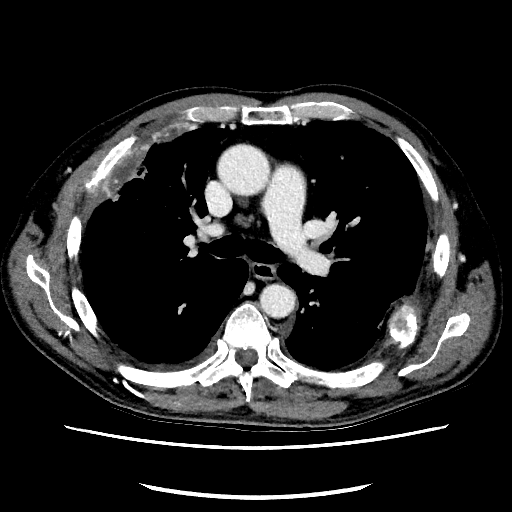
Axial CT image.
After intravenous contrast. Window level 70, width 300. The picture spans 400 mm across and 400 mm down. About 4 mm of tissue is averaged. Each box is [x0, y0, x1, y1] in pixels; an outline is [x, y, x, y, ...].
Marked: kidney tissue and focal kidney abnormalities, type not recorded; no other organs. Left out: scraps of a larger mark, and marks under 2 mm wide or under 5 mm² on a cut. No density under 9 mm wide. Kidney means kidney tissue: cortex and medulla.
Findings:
This slice is roughly 14 cm above the level of the kidneys and shows no kidney.